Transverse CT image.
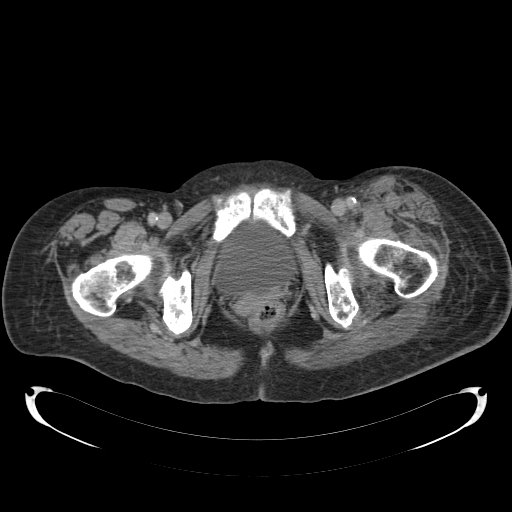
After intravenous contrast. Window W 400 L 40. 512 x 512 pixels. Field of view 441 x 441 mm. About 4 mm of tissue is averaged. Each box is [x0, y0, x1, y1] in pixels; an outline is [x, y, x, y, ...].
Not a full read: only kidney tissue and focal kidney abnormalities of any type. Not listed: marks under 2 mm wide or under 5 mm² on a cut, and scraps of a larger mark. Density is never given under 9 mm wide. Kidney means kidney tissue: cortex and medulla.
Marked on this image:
No kidney is on this slice, which lies roughly 14 cm below the level of the kidneys.